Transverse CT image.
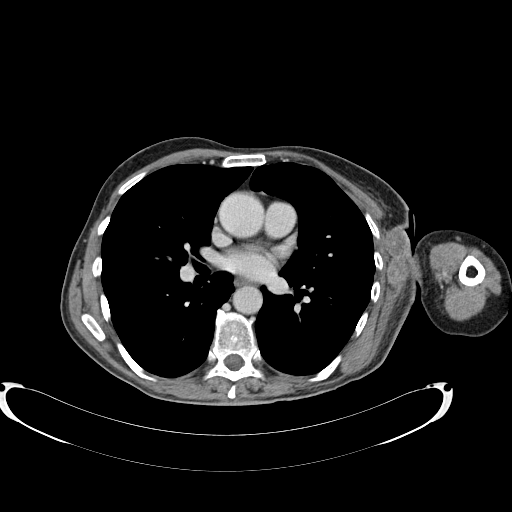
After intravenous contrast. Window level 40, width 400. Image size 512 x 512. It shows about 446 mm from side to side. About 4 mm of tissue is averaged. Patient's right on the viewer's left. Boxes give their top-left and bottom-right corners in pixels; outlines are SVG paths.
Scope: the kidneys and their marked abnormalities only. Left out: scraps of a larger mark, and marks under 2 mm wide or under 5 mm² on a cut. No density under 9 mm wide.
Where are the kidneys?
The slice lies above the level of the kidneys, by about 14 cm; no kidney tissue is cut.
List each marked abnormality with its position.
None.